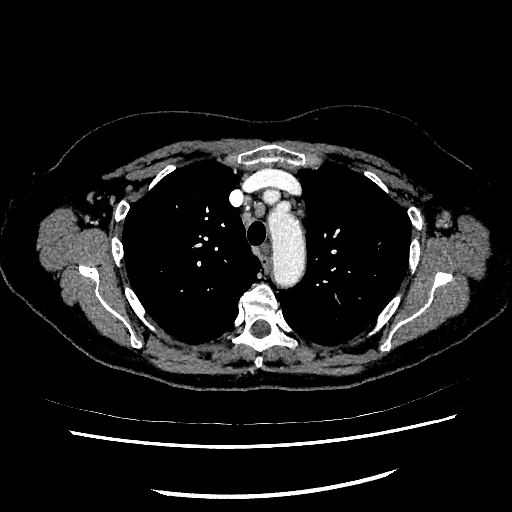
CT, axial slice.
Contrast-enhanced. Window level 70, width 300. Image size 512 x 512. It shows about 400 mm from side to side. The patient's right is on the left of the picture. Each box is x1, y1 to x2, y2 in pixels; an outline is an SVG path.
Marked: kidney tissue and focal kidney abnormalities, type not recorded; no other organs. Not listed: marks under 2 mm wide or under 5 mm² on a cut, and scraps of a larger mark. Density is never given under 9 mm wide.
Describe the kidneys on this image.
The slice lies above the level of the kidneys, by about 18 cm; no kidney tissue is cut.